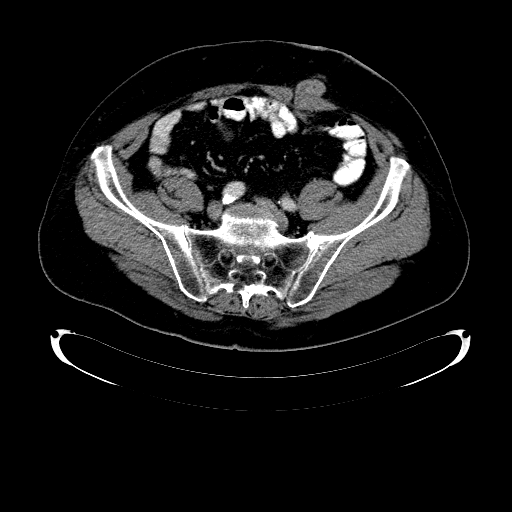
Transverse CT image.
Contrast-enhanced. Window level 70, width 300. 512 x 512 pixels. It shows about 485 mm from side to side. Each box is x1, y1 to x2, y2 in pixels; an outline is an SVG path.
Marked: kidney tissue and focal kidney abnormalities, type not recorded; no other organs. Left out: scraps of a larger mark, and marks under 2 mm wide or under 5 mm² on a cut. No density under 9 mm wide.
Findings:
This slice is about 7 cm below the level of the kidneys and shows no kidney.